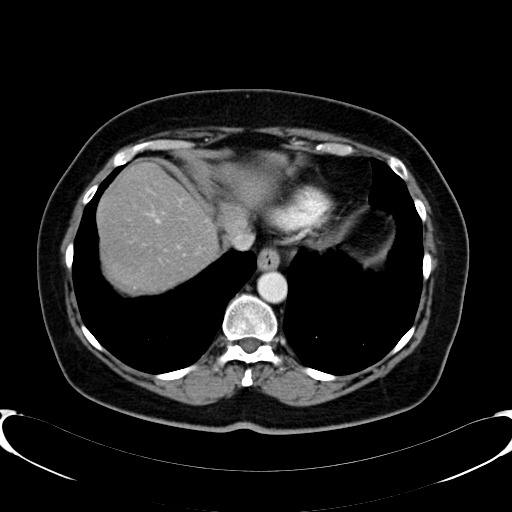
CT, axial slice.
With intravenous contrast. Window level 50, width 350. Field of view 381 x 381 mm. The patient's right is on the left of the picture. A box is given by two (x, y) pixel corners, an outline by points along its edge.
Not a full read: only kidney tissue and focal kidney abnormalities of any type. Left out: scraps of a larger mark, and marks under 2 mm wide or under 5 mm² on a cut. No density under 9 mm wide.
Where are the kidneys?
The slice lies above the level of the kidneys, by about 6 cm; no kidney tissue is cut.
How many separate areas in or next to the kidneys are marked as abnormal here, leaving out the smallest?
None.